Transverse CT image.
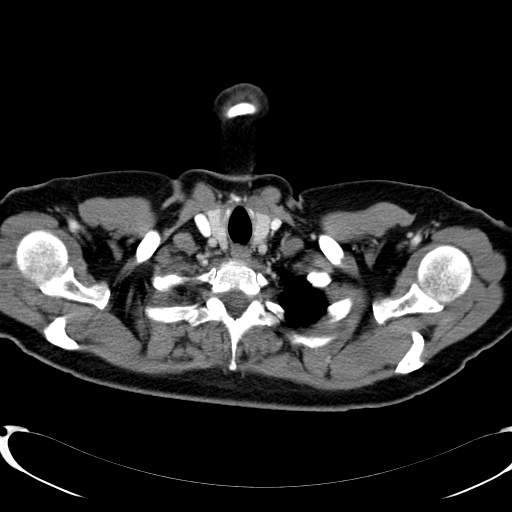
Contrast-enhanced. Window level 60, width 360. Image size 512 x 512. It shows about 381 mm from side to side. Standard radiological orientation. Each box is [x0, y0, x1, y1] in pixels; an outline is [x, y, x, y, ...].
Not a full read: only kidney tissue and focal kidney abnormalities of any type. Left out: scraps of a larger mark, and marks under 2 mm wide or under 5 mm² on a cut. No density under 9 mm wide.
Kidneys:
No kidney is on this slice, which lies about 25 cm above the level of the kidneys.